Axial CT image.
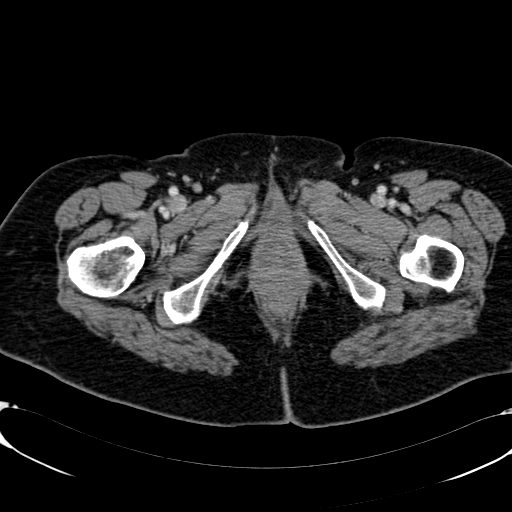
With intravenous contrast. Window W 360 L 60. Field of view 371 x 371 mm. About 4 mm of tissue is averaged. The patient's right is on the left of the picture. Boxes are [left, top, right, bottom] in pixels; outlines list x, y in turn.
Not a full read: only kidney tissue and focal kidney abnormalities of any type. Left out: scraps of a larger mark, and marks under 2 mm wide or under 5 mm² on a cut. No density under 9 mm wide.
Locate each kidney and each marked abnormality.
No kidney is on this slice, which lies about 21 cm below the level of the kidneys.